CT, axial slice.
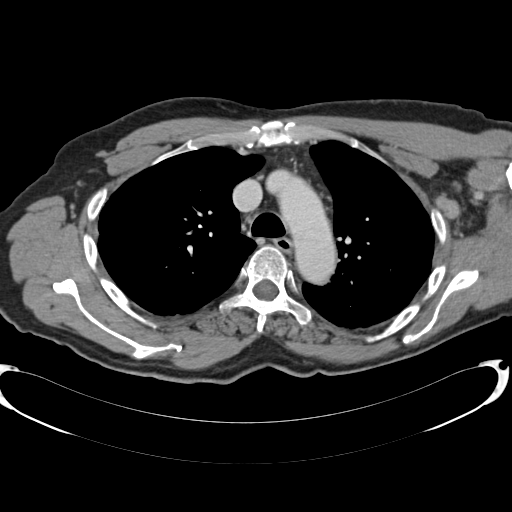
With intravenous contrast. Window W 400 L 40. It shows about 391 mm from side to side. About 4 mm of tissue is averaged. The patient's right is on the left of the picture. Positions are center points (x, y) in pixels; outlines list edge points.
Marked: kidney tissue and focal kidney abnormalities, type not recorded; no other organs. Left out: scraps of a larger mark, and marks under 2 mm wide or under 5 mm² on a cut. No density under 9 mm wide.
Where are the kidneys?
This slice is about 21 cm above the level of the kidneys and shows no kidney.
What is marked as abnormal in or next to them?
None.